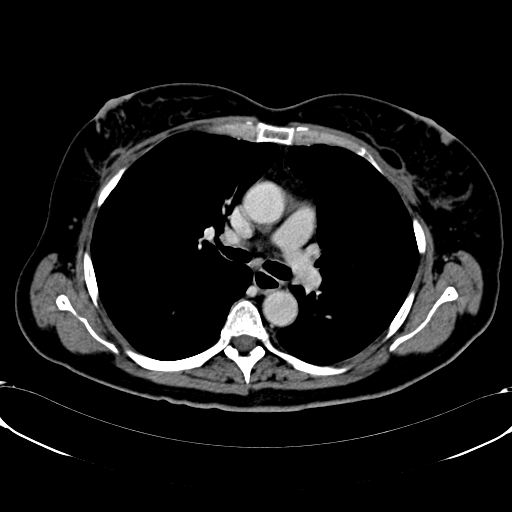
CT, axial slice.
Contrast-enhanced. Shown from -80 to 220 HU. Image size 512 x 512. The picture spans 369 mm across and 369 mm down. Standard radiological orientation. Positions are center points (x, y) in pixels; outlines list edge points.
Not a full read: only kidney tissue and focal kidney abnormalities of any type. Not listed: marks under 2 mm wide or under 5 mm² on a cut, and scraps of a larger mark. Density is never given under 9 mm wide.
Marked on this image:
This slice is about 15 cm above the level of the kidneys and shows no kidney.